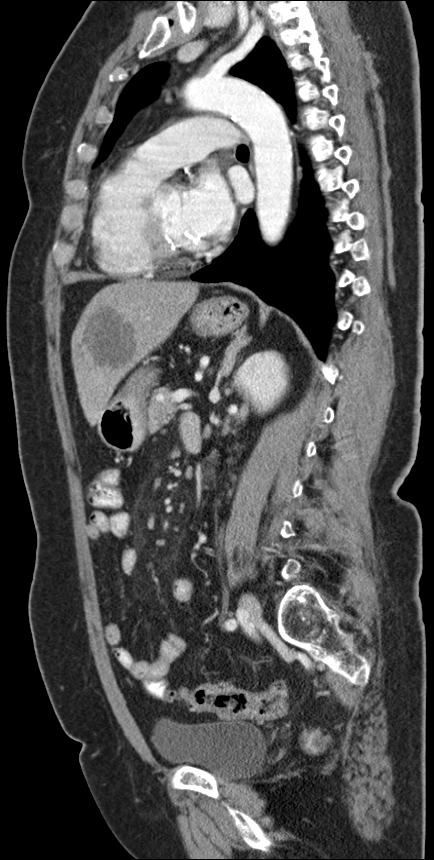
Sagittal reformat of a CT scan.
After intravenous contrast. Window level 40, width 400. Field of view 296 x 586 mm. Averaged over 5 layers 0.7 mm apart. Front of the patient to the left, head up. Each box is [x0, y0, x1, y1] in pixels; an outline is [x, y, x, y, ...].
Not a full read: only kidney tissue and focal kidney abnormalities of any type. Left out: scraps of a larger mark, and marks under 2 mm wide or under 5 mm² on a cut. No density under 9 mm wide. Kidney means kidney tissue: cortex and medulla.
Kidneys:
Left kidney tissue: outline [263, 353, 275, 353, 281, 357, 283, 367, 287, 376, 287, 387, 282, 397, 276, 403, 273, 404, 271, 408, 264, 413, 258, 413, 249, 403, 246, 402, 244, 395, 237, 391, 235, 387, 235, 378, 250, 357].
No focal abnormality is marked in the left kidney on this image.